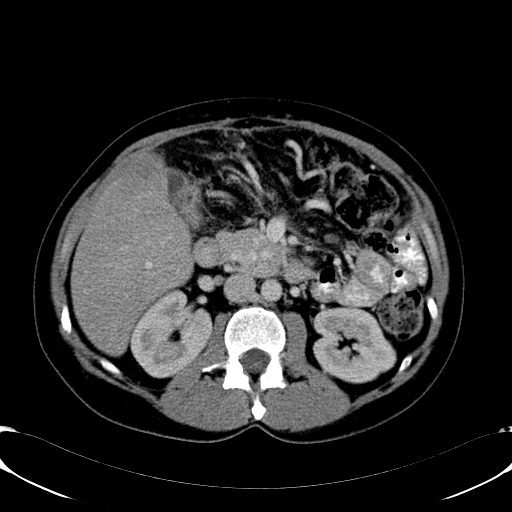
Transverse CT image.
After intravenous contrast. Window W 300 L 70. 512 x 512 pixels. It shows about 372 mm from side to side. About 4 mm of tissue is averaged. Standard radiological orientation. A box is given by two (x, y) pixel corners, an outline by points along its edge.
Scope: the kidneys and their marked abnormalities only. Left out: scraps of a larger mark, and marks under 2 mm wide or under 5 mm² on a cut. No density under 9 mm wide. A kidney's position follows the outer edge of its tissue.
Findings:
The right renal parenchyma is at (129, 289)-(214, 380); the slice crosses its middle third. Left kidney tissue: (311, 306)-(398, 384).
No focal abnormality is marked in either kidney on this image.